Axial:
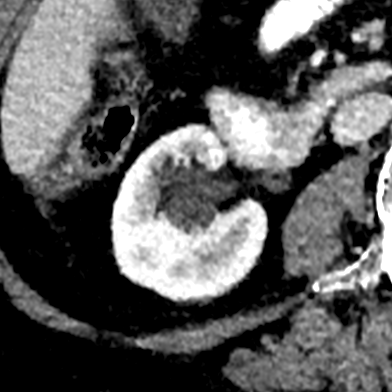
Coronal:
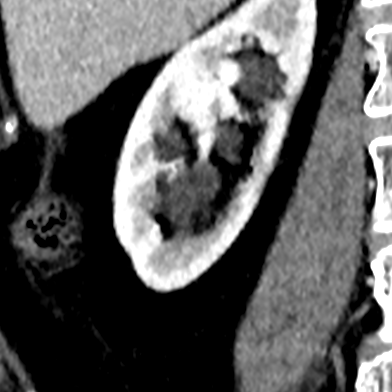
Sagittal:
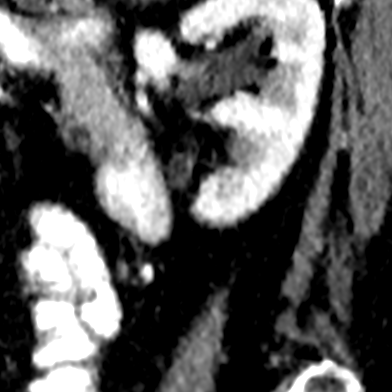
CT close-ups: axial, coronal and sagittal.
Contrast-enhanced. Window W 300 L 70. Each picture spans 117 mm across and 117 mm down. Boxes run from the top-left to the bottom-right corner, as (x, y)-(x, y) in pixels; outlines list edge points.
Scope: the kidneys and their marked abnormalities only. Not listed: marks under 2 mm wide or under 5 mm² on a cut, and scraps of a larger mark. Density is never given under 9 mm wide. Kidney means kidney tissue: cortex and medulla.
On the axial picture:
Right kidney (107, 121)-(269, 303).
The right kidney shows no marked abnormality here.
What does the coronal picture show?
Right kidney tissue: (108, 0)-(321, 296).
No abnormality is recorded in the right kidney on this cut.
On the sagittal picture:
Right kidney (179, 0)-(329, 228) (partly outside the picture).
The right kidney shows no marked abnormality here.